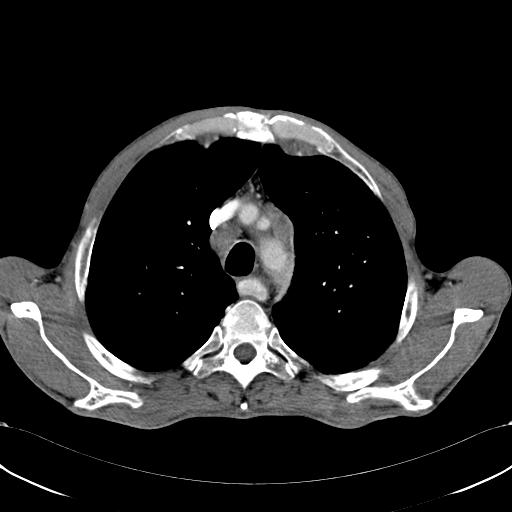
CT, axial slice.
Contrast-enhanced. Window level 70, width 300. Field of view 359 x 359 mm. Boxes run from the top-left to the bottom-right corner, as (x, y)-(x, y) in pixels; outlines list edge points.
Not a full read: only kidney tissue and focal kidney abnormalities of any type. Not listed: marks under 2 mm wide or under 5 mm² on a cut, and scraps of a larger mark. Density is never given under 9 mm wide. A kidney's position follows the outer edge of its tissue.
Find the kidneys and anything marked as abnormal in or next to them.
This slice is about 24 cm above the level of the kidney and shows no kidney.